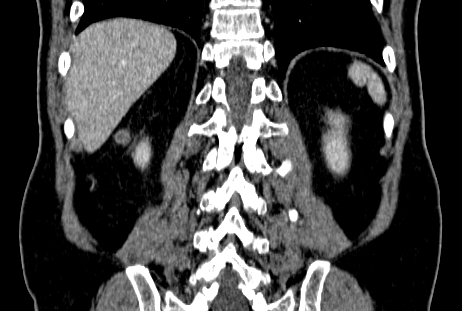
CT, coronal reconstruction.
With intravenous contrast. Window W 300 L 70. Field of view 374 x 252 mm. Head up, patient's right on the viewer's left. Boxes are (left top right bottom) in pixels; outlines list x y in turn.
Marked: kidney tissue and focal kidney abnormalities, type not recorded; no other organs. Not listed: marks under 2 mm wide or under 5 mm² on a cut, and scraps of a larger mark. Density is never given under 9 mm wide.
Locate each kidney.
Right kidney (133 139 151 169). The left renal parenchyma is at (324 111 351 178).
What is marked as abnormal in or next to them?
No focal abnormality is marked in either kidney on this image.